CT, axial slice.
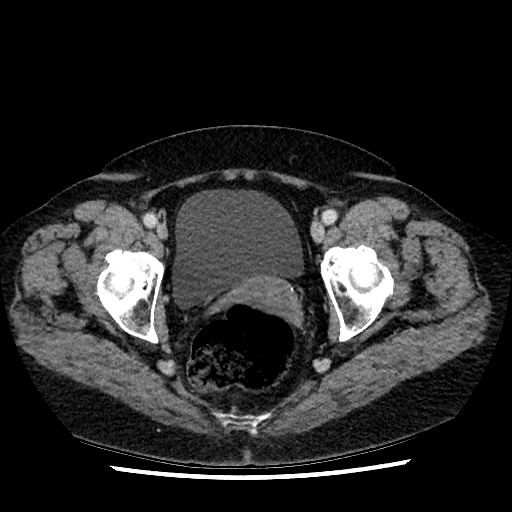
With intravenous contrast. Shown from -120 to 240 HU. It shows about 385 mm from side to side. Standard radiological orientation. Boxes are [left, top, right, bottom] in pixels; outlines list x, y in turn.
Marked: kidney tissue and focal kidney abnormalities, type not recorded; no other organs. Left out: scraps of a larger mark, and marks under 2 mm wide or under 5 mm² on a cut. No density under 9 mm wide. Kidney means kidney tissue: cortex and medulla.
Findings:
No kidney is on this slice, which lies about 16 cm below the level of the kidneys.